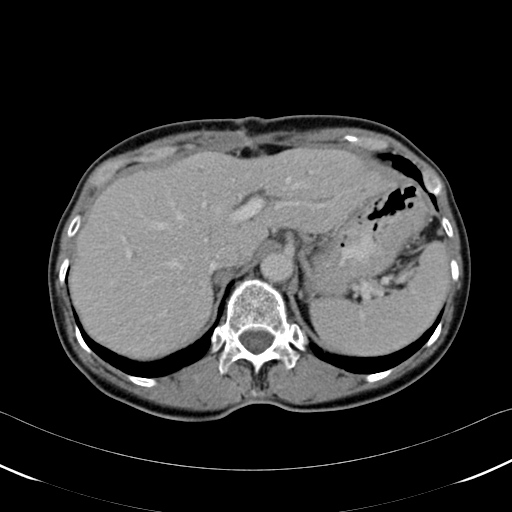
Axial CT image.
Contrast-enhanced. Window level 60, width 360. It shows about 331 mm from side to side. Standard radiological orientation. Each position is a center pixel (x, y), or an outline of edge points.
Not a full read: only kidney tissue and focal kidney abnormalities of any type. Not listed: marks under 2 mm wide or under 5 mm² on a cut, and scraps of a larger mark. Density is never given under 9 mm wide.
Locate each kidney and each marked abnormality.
No kidney is on this slice, which lies less than 3 cm above the level of the kidneys.